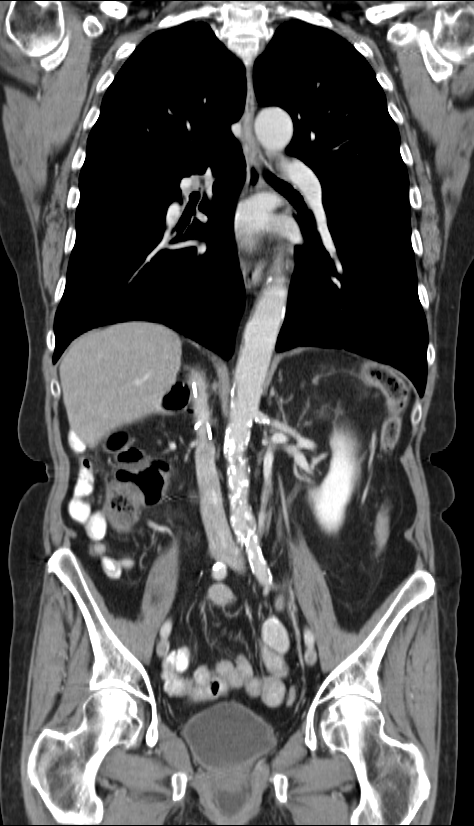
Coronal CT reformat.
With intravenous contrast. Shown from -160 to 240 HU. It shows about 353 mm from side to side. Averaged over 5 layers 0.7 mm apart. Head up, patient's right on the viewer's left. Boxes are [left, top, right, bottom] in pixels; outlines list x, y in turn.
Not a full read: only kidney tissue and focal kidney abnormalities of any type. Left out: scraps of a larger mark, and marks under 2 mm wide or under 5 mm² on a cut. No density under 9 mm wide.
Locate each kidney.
The right kidney is not seen on this cut. Left kidney tissue: [310, 431, 358, 532].
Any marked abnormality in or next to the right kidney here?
No.
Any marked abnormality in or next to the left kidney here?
No. No abnormality is recorded in the left kidney on this cut.